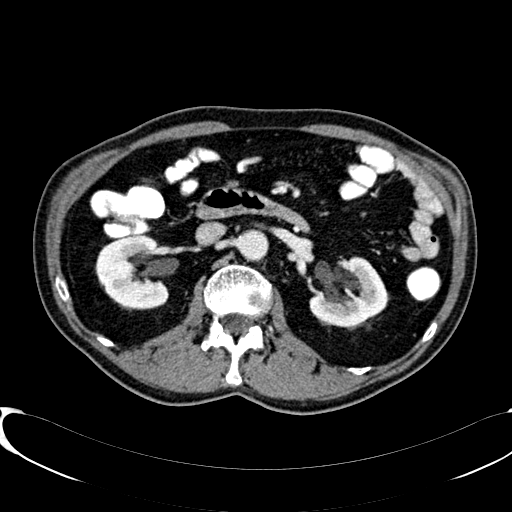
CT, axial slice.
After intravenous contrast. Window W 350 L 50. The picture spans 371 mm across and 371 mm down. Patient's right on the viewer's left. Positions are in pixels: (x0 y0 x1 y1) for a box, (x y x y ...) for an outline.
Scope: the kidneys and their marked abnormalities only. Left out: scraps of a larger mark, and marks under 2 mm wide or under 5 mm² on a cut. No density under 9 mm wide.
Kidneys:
Right kidney tissue: (94 234 169 312), at the level of its mid portion. The left renal parenchyma is at (308 255 390 329), cut through its mid portion.
No focal abnormality is recorded in either kidney on this cut.